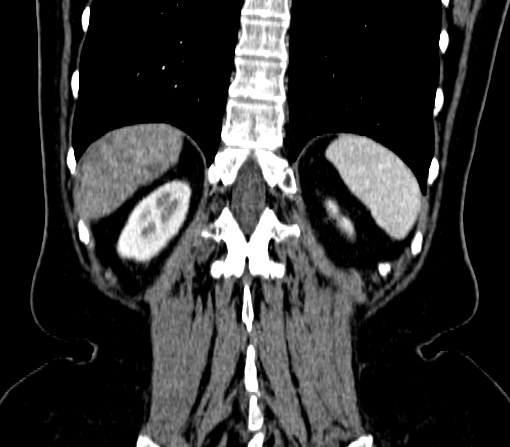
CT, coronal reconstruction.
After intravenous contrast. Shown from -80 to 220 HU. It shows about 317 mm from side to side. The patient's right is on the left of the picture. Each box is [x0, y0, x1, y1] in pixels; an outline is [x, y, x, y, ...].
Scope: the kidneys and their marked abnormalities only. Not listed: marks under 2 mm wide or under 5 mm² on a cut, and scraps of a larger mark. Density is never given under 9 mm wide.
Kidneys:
Right kidney [115, 179, 193, 263]. Left kidney tissue: [325, 199, 357, 239].
No focal abnormality is marked in either kidney on this image.